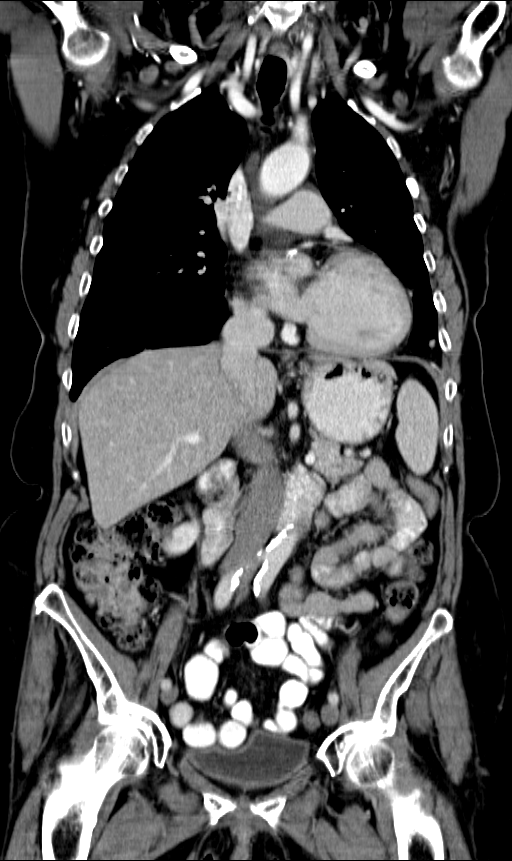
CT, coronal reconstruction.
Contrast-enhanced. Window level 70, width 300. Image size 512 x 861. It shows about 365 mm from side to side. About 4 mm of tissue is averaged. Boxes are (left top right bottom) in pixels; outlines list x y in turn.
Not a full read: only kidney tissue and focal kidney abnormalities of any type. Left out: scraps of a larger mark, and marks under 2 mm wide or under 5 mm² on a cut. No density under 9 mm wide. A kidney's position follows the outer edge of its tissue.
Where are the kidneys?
Right kidney tissue: outline (187 522 196 522 198 525 198 535 195 542 188 551 182 555 177 555 176 556 170 555 166 551 166 543 168 539 177 527). The left kidney is not seen on this cut.
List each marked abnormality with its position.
The right kidney shows no marked abnormality here.